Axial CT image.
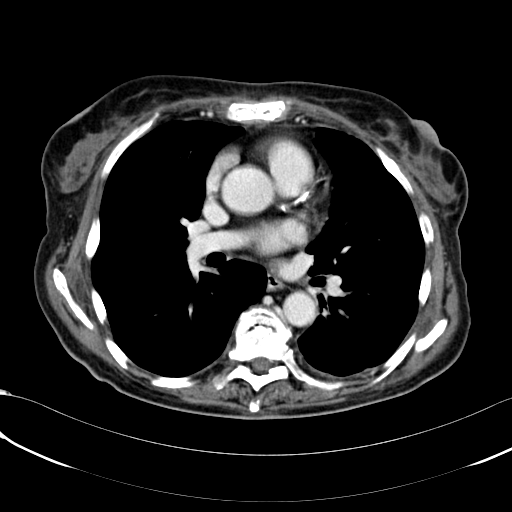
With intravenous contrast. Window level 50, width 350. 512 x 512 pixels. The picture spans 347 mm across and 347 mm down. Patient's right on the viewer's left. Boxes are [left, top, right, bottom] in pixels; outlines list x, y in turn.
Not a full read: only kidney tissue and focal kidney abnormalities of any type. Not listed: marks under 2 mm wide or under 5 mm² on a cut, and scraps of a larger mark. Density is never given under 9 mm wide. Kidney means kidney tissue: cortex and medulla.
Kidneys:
The slice lies above the level of the kidneys, by roughly 10 cm; no kidney tissue is cut.